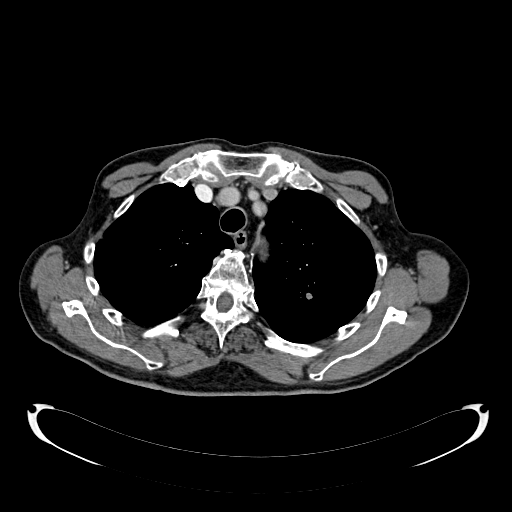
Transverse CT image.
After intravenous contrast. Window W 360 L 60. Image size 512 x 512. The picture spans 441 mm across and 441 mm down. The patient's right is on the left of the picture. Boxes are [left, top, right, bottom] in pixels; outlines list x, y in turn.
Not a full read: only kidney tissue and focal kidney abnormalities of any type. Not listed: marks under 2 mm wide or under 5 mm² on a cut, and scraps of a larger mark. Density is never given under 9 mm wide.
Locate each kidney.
The slice lies above the level of the kidneys, by roughly 21 cm; no kidney tissue is cut.
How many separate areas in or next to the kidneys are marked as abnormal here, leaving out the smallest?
None.